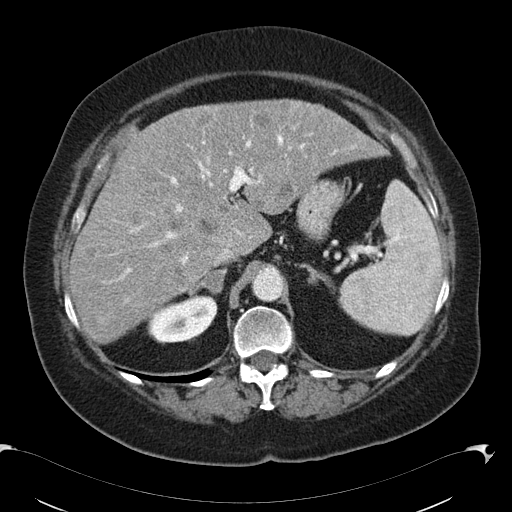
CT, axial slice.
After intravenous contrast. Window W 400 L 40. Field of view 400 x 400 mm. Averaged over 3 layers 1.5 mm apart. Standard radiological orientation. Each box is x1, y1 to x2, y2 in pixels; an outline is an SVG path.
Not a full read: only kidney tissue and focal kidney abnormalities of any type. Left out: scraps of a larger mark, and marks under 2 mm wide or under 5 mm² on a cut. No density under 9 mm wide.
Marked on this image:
Right kidney tissue: x1=149 y1=296 x2=219 y2=345, at the level of its upper third. This cut lies at the very end of the left kidney.
The right kidney shows no marked abnormality here.